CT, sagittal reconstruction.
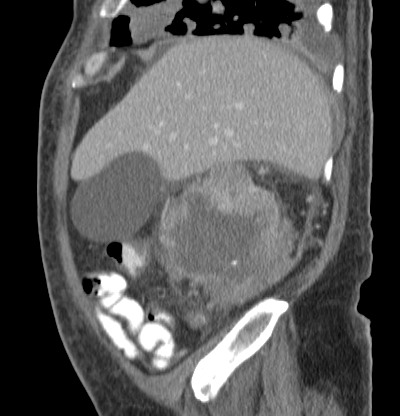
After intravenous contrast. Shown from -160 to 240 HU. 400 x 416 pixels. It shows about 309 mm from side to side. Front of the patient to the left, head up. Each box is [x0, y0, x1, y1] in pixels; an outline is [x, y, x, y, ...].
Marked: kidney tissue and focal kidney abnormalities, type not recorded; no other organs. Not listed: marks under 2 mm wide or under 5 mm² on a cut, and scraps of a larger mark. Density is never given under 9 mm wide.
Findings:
On the right, this cut meets only the focal abnormality; it joins the kidney tissue on other slices.
[{"finding": "focal abnormality", "kidney": "right", "size": "115 x 110 mm", "density": "average density 40 HU", "location": "outline [227, 161, 239, 161, 248, 169, 254, 183, 257, 186, 268, 190, 271, 193, 271, 196, 278, 205, 278, 216, 280, 218, 289, 218, 291, 220, 291, 224, 294, 226, 296, 234, 300, 235, 302, 239, 294, 244, 295, 248, 290, 255, 292, 257, 300, 257, 300, 260, 294, 266, 293, 271, 287, 274, 282, 281, 264, 290, 261, 290, 261, 295, 250, 298, 248, 301, 242, 302, 238, 305, 234, 305, 226, 309, 220, 309, 223, 307, 225, 305, 218, 303, 216, 300, 209, 296, 203, 295, 203, 291, 201, 289, 191, 288, 189, 286, 188, 281, 174, 282, 168, 279, 169, 273, 166, 272, 165, 268, 169, 262, 164, 257, 166, 254, 163, 252, 162, 242, 159, 234, 156, 231, 156, 227, 161, 224, 159, 220, 162, 218, 159, 214, 162, 213, 164, 210, 161, 208, 163, 200, 168, 197, 179, 195, 187, 186, 193, 185, 206, 178, 213, 165]"}]